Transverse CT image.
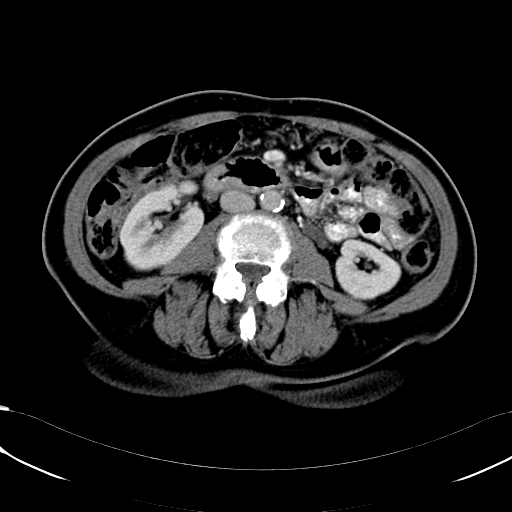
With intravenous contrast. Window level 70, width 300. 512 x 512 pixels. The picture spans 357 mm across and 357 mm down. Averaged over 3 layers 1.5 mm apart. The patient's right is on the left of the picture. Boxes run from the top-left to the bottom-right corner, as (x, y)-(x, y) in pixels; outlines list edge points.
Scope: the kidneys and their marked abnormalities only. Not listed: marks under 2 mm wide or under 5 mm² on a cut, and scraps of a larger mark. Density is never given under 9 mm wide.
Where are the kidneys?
Right kidney tissue: in two parts, outline (165, 186) (172, 186) (173, 188) (176, 188) (177, 196) (173, 197) (176, 197) (172, 200) (171, 207) (168, 209) (164, 209) (163, 211) (157, 211) (153, 213) (152, 220) (154, 221) (154, 228) (156, 234) (161, 234) (166, 229) (173, 227) (178, 221) (178, 219) (181, 217) (182, 212) (191, 207) (201, 209) (202, 213) (204, 214) (204, 224) (196, 233) (195, 237) (171, 261) (159, 265) (158, 267) (149, 268) (148, 270) (141, 270) (140, 268) (132, 265) (126, 258) (125, 249) (121, 245) (120, 241) (120, 229) (122, 228) (123, 222) (128, 216) (129, 211) (131, 210) (133, 205) (137, 204) (143, 196) (150, 194) (152, 191) (157, 191) (158, 189) (164, 188) and (176, 180)-(198, 196), at the level of its middle third. Left kidney tissue: (334, 238)-(403, 302).
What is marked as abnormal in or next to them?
No focal abnormality is marked in either kidney on this image.